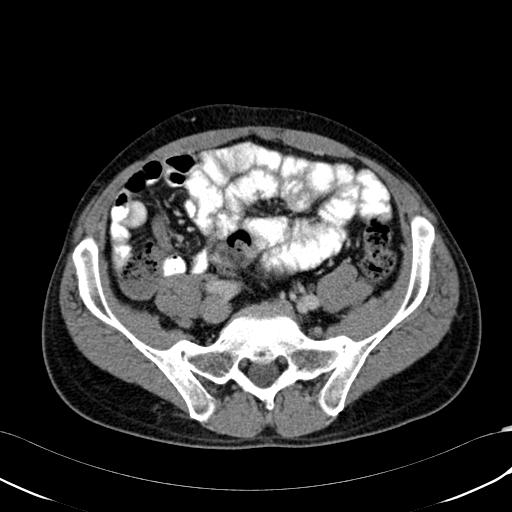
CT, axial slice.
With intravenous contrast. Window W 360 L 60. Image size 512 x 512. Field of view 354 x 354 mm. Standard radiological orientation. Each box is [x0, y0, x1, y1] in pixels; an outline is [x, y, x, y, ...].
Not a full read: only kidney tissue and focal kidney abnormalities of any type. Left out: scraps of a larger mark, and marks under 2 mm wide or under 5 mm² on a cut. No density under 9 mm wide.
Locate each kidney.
The slice lies below the level of the kidneys, by roughly 6 cm; no kidney tissue is cut.
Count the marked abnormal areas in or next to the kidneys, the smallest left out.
None.